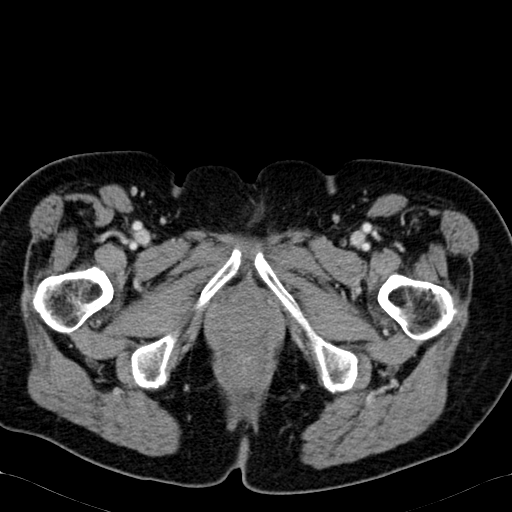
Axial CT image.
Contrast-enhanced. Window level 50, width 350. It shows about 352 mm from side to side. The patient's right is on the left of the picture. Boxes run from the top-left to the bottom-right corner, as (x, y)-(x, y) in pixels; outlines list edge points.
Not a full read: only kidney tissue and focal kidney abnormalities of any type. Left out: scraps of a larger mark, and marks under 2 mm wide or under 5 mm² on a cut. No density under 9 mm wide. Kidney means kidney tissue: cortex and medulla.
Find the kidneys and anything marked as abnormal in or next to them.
No kidney is on this slice, which lies roughly 20 cm below the level of the kidney.